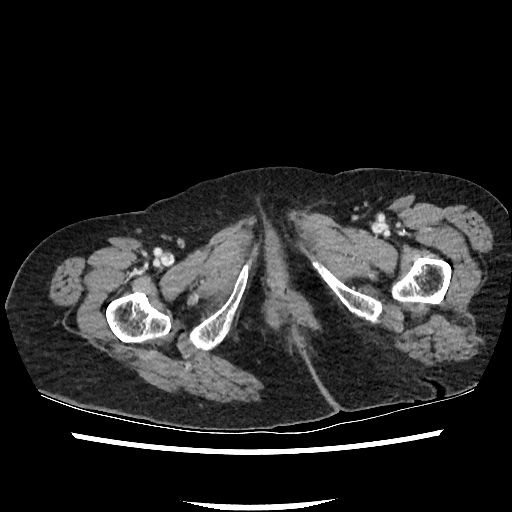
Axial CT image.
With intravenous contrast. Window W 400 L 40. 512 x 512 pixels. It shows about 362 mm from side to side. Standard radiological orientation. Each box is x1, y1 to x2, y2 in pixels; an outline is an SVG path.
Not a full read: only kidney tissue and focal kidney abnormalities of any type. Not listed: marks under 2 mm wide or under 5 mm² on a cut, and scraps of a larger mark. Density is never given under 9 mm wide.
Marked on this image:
This slice is about 21 cm below the level of the kidneys and shows no kidney.